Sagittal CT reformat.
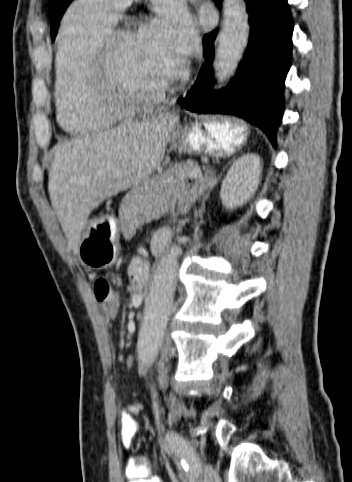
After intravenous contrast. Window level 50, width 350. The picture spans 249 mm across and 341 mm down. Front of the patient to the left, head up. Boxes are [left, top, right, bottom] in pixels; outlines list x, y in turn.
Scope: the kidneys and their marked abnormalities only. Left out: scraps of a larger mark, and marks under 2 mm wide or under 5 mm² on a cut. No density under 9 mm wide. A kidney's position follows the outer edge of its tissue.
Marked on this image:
Left kidney [219, 153, 262, 212].
No focal lesion is recorded in the left kidney on this cut.